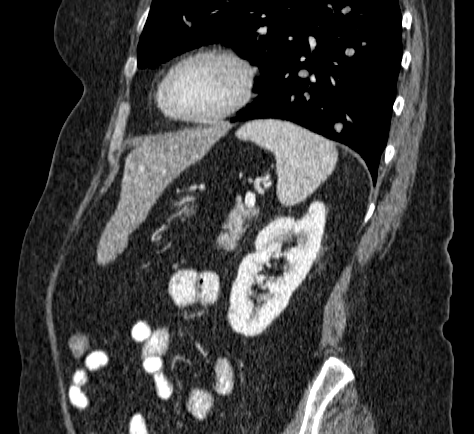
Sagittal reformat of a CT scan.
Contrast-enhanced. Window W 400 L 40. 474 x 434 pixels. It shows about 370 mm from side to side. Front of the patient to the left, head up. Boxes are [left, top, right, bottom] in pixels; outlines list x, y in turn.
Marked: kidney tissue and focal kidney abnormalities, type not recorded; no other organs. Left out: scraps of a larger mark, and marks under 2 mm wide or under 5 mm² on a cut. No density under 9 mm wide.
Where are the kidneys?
The left renal parenchyma is at [227, 202, 328, 338].
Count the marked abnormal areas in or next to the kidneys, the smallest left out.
One.
- Left renal abnormality, at [253, 247, 258, 254]; seen only at its margin on this cut.